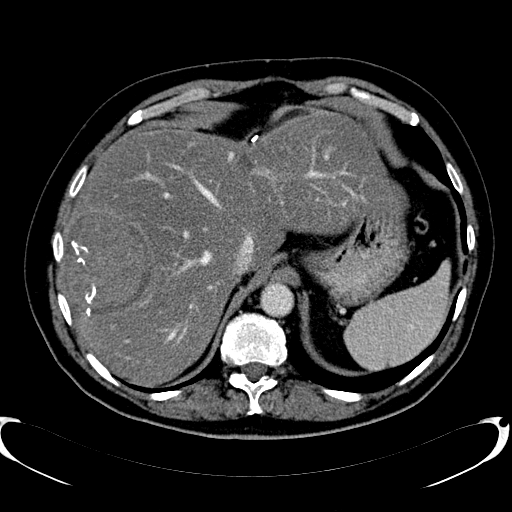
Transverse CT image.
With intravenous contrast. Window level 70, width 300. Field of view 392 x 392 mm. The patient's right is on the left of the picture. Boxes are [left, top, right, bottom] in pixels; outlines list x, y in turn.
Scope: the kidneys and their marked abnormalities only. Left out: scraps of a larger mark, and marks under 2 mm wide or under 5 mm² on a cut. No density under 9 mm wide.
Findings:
This slice is less than 3 cm above the level of the kidneys and shows no kidney.